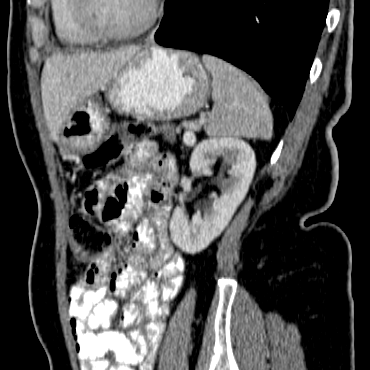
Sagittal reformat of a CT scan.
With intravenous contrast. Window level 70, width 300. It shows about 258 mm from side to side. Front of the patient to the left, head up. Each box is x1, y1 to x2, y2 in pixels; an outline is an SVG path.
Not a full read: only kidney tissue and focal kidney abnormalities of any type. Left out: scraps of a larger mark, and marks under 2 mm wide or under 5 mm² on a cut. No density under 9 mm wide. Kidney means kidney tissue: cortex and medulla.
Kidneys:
Left kidney tissue: outline M209 138H240L253 149L256 155V169L247 194L241 202V204L235 210V213L231 221L225 228V230L203 250L200 252H196L194 254H188L186 252H182L175 245L174 240L171 237V217L177 207H184V210L190 220L195 215L202 213L210 203L211 198L213 196H216L220 192L221 186L225 179L228 177V171L230 168V167L225 163L228 158V157L226 155L224 157H220L210 168L205 170L203 174L192 172L190 161L194 149L199 146L203 140H207Z.
The left kidney shows no marked focal abnormality here.